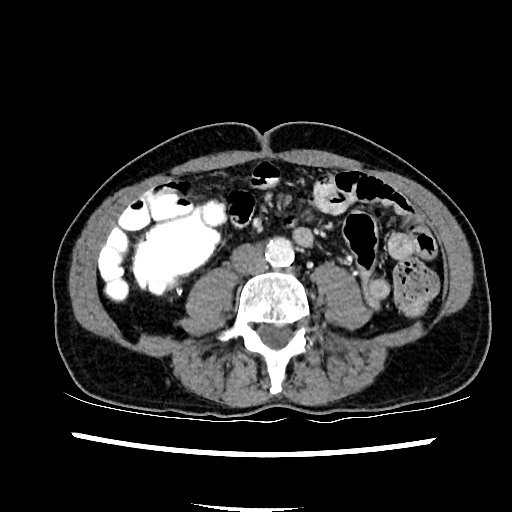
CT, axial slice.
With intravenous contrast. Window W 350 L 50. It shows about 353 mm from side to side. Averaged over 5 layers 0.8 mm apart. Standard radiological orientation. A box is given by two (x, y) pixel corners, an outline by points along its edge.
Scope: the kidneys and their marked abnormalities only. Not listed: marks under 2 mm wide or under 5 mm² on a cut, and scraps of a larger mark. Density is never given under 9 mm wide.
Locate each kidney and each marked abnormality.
The slice lies below the level of the kidneys, by roughly 3 cm; no kidney tissue is cut.